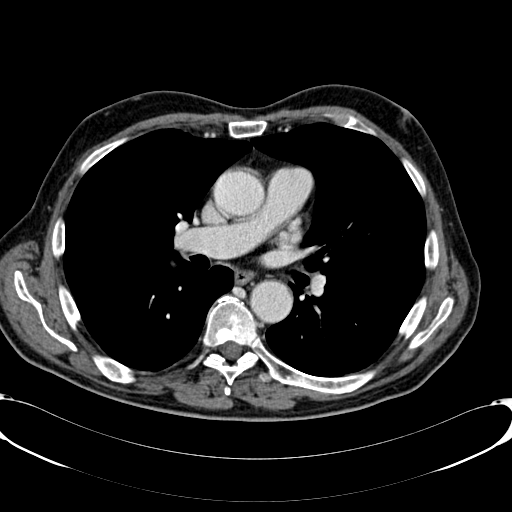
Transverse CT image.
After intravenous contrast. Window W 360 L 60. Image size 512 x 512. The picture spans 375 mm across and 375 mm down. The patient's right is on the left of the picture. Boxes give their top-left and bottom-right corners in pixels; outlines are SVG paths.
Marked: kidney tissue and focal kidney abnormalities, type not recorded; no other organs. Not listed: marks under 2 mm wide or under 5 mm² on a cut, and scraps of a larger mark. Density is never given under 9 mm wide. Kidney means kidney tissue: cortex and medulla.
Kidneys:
This slice is about 14 cm above the level of the kidneys and shows no kidney.